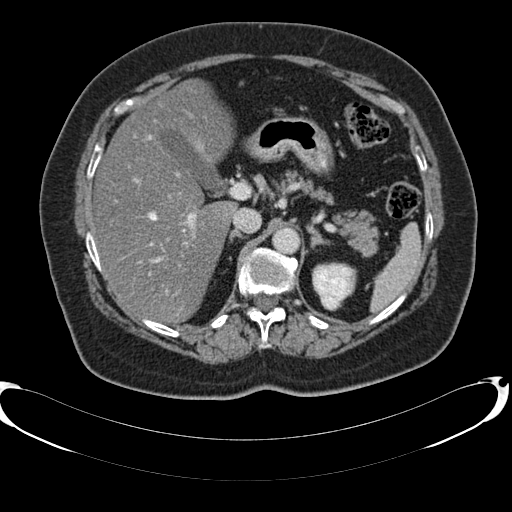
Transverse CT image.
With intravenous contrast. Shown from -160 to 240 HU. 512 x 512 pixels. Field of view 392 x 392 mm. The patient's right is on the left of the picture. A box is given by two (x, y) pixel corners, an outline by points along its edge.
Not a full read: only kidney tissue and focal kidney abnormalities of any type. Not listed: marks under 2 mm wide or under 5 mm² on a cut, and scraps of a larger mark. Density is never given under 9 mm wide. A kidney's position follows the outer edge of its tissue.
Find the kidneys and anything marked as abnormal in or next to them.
The right kidney is not seen on this cut. Left kidney (310, 262)-(357, 311), cut through its upper pole.
The left kidney shows no marked focal lesion here.